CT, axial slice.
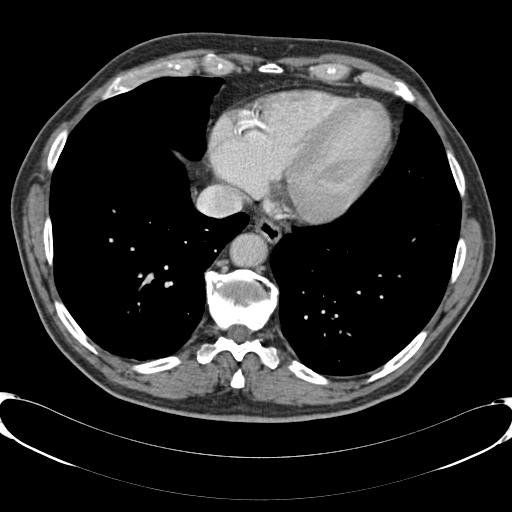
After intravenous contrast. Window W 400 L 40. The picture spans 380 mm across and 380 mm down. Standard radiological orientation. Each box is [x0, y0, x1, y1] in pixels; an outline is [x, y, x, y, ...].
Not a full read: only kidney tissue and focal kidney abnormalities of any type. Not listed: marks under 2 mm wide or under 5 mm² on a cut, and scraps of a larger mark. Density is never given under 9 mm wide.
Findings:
No kidney is on this slice, which lies roughly 6 cm above the level of the kidneys.